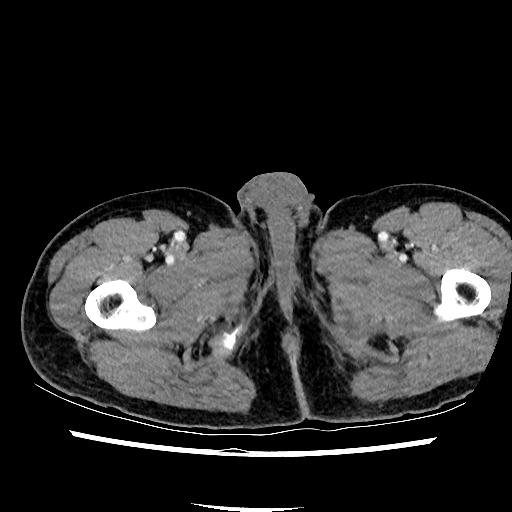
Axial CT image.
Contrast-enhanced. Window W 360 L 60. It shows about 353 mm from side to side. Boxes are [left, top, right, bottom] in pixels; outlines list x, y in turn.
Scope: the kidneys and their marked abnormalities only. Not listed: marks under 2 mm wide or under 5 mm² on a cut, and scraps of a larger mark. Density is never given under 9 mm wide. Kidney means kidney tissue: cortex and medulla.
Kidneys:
This slice is roughly 25 cm below the level of the kidneys and shows no kidney.